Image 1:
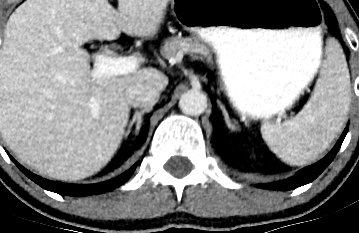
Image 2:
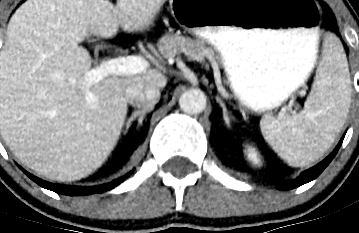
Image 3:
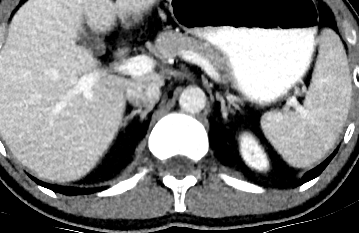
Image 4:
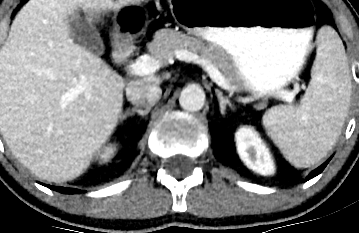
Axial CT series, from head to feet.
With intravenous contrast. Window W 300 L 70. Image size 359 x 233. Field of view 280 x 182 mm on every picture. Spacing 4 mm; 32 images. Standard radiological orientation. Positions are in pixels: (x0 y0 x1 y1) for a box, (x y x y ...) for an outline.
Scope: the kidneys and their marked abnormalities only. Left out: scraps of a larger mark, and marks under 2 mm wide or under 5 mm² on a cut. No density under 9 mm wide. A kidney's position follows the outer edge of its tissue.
Left kidney: first seen on image 2. Right kidney: first seen on image 4. Images 1 to 4: no focal abnormality recorded.
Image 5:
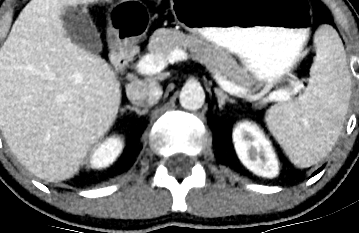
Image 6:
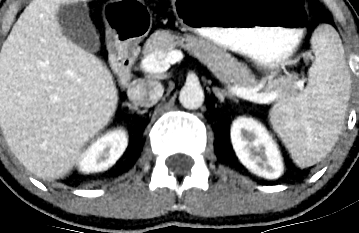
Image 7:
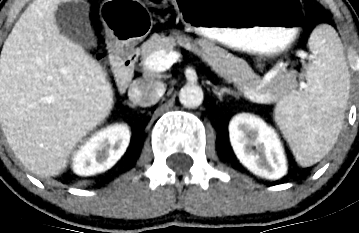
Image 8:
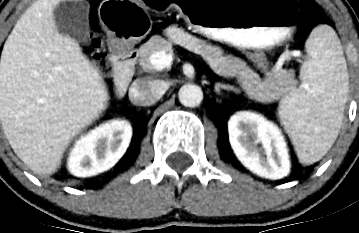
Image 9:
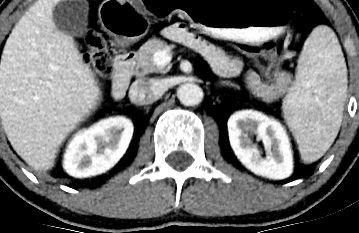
Image 8: right kidney (66 117 134 180) and left kidney (226 109 292 182). Images 5 to 9: no focal abnormality recorded.
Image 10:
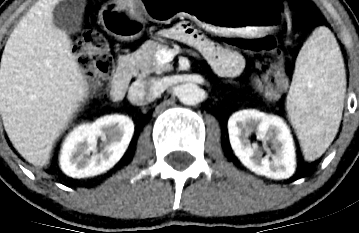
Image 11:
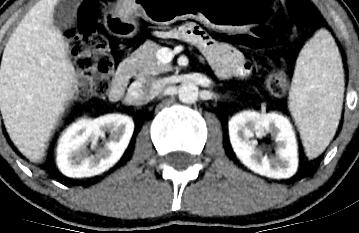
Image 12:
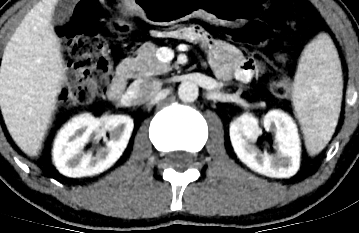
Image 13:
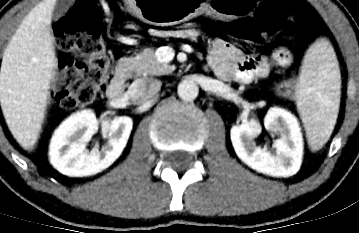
On image 11, right kidney (55 112 136 180) and left kidney (227 108 300 181). Images 10 to 13: no focal abnormality recorded.
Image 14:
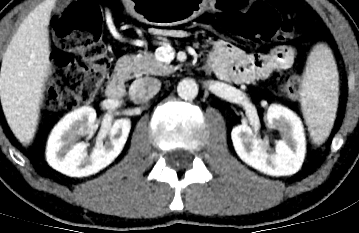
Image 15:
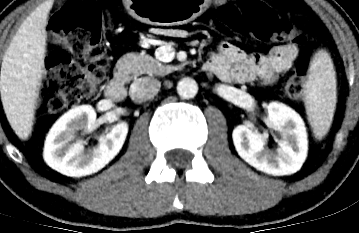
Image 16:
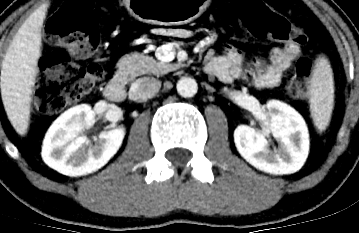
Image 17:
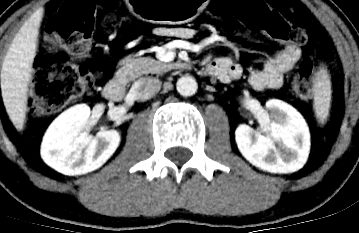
Image 16: right kidney (39 102 126 178) and left kidney (232 97 311 178). No focal abnormality is marked on images 14 to 17.
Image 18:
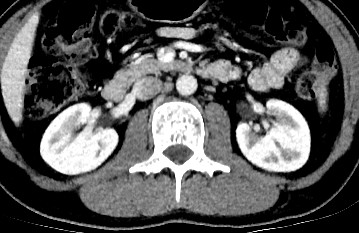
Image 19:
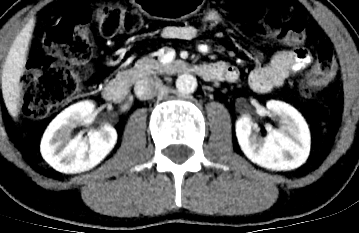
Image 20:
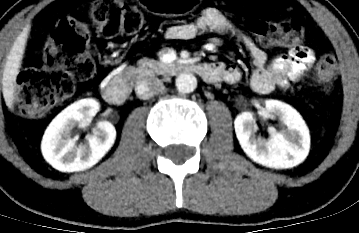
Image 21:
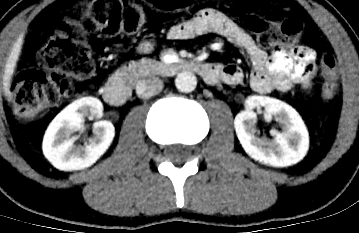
Image 18: right kidney (38 102 120 176) and left kidney (234 96 313 174). Images 18 to 21: no focal abnormality recorded.
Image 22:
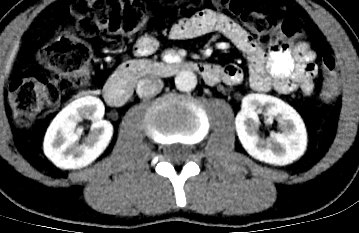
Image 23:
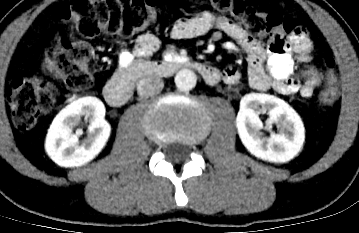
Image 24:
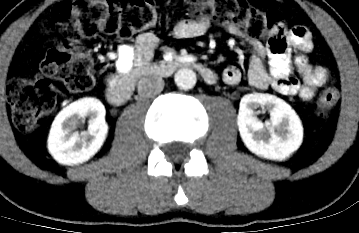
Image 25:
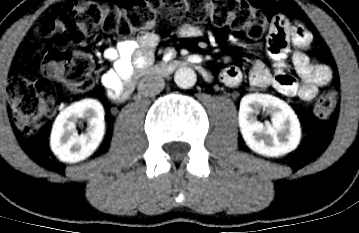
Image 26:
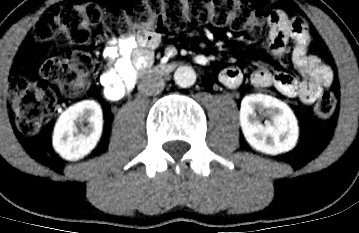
Image 26: right kidney (52 98 105 162) and left kidney (238 91 300 157). Images 22 to 26: no focal abnormality recorded.
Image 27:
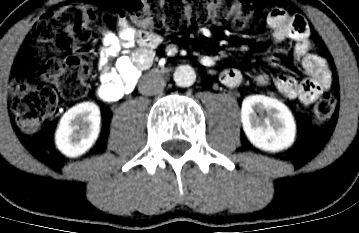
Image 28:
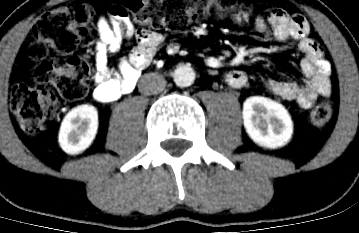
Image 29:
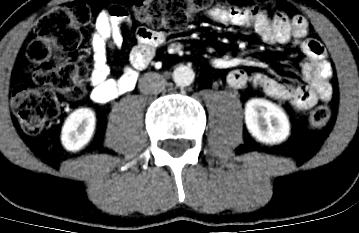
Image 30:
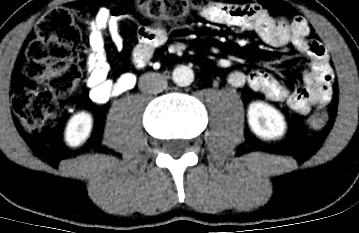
Image 30: right kidney (64 109 94 150) and left kidney (246 100 287 142). No focal abnormality is marked on images 27 to 30.
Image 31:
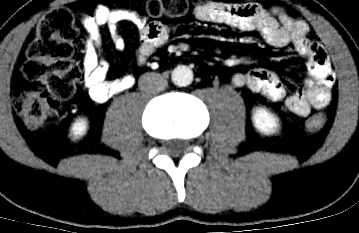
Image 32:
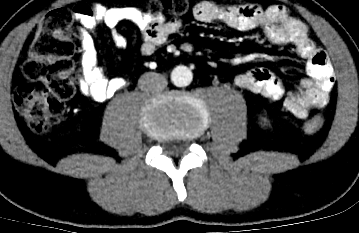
Images 31 to 32: no focal abnormality recorded. The left kidney ends on image 31. The right kidney ends on image 31.
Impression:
Right kidney: about 11.5 cm long, about 170 mL of kidney tissue, no marked focal abnormalities.
Left kidney: about 12.5 cm long, about 190 mL of kidney tissue, no marked focal abnormalities.